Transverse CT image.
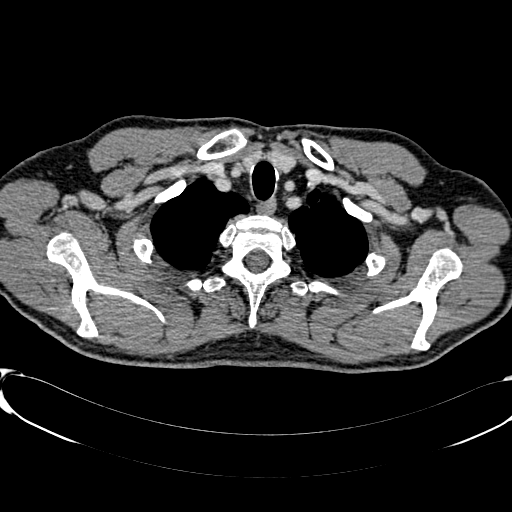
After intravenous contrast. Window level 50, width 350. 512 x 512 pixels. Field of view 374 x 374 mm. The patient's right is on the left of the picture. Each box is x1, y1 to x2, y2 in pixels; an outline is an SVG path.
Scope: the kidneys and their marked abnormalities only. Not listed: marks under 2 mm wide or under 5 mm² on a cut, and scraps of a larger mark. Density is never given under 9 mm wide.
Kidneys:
No kidney is on this slice, which lies about 24 cm above the level of the kidneys.